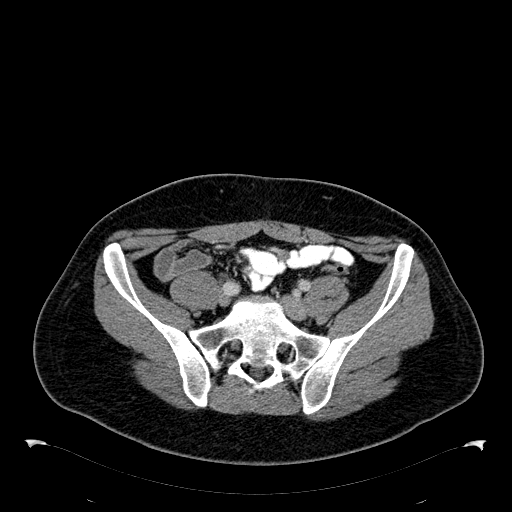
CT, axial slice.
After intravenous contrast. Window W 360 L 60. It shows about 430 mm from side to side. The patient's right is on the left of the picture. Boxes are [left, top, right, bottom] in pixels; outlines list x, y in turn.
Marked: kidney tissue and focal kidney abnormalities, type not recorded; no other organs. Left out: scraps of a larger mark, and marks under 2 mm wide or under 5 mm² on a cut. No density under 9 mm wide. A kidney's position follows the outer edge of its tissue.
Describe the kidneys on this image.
This slice is about 10 cm below the level of the kidneys and shows no kidney.